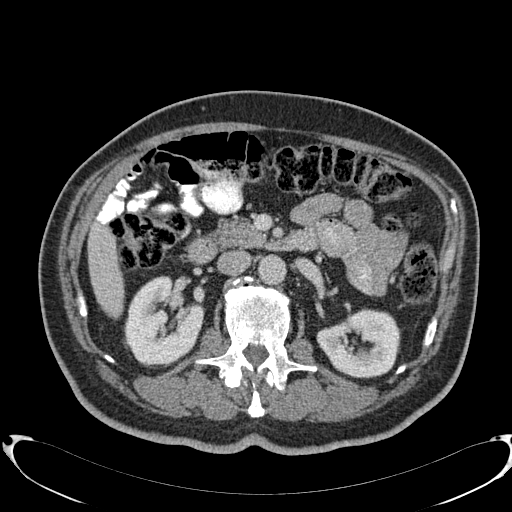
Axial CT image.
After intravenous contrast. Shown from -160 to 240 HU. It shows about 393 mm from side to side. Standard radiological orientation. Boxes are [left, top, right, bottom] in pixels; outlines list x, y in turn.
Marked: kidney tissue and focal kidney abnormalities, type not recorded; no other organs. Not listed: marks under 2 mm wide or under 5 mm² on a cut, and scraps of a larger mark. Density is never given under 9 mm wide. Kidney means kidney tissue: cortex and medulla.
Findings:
Right kidney tissue: outline [158, 277, 169, 277, 169, 279, 172, 281, 168, 301, 160, 302, 156, 306, 156, 311, 162, 310, 167, 315, 167, 322, 158, 331, 159, 339, 164, 339, 165, 337, 175, 333, 178, 324, 181, 320, 184, 319, 184, 310, 187, 309, 189, 306, 202, 306, 203, 320, 201, 330, 198, 333, 197, 339, 195, 340, 193, 347, 190, 349, 188, 353, 179, 358, 177, 361, 168, 363, 167, 365, 147, 365, 146, 363, 138, 361, 135, 358, 132, 349, 126, 343, 125, 327, 126, 320, 129, 316, 130, 305, 132, 304, 135, 294, 140, 291, 141, 288, 144, 287, 147, 283, 154, 279, 157, 279], at the level of its interpolar region. Left kidney tissue: outline [360, 310, 382, 311, 383, 313, 391, 315, 395, 320, 397, 327, 399, 328, 399, 347, 397, 348, 395, 365, 392, 367, 390, 371, 382, 375, 379, 375, 378, 377, 352, 377, 351, 375, 341, 373, 332, 365, 330, 358, 320, 348, 318, 343, 319, 331, 323, 330, 324, 328, 338, 326, 339, 324, 343, 323, 345, 320].
No abnormality is recorded in either kidney on this cut.